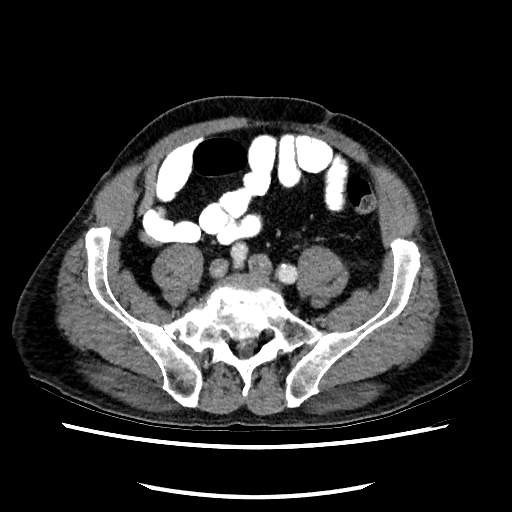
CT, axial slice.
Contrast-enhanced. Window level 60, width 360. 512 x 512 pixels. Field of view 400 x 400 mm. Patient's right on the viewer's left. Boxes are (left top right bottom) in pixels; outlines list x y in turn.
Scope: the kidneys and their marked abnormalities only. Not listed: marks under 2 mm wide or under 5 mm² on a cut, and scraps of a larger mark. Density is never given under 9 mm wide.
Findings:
The slice lies below the level of the kidneys, by roughly 8 cm; no kidney tissue is cut.